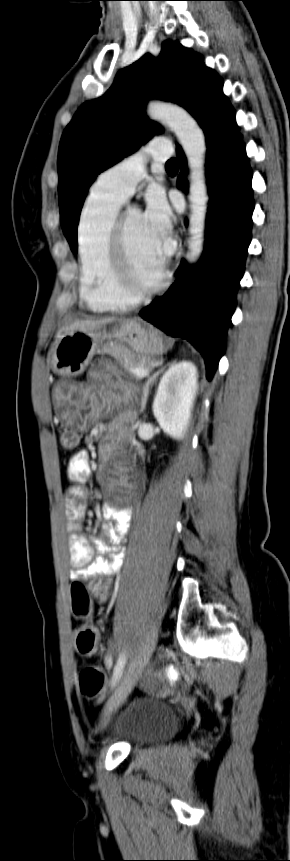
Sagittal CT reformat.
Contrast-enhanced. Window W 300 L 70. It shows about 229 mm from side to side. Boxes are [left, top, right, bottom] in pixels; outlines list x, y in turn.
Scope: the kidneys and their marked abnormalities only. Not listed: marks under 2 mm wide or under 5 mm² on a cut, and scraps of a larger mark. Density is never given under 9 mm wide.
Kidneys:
Left kidney tissue: [151, 360, 199, 438].